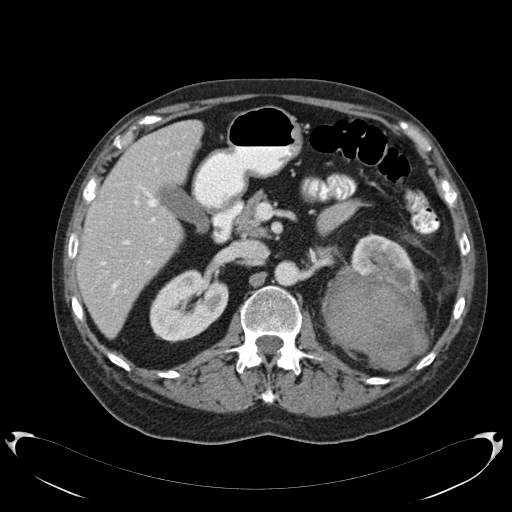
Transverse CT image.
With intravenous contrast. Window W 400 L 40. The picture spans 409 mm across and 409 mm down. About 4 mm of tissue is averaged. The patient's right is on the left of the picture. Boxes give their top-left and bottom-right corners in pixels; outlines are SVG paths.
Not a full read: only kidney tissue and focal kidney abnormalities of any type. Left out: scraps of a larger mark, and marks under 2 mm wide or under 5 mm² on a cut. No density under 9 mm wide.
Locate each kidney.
Right kidney tissue: outline M190 270H195L196 272L202 274V277L206 280H209L211 284L214 282L225 284V286L228 288V303L225 306L222 314L214 322L211 323L203 332L195 335L192 338L178 340L177 342H170L169 340H165L159 337L154 332L150 319L151 307L153 306L154 300L158 296L160 290L166 284L171 282L174 278L178 277L180 274L189 272Z; the slice crosses its mid portion. Left kidney tissue: outline M369 235L381 236L385 239L391 240L400 245L404 249L411 260L414 268L420 272L418 278V292L413 290V273L406 267L400 266L391 268H378L376 270H373L368 275H363L352 268L353 254L355 248L360 240Z.
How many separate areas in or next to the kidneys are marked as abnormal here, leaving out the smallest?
One.
- Focal abnormality of the left kidney, 93 x 82 mm, outline M399 266H404L412 270L413 289L417 292L418 298L425 309L424 329L427 337V351L421 356L413 357L411 363L407 367L398 371H390L389 369H380L374 367V365H371L372 362L365 352L352 348H344V346L336 343L333 340L326 326L323 301H325L327 293L332 287L334 280L342 274L340 272H342L343 269L347 268L345 267L353 268L364 275H367L372 270H375L377 268H390Z; attenuation near 50 HU, darker than the nearby kidney tissue (about 85 HU).
The right kidney shows no marked focal abnormality here.